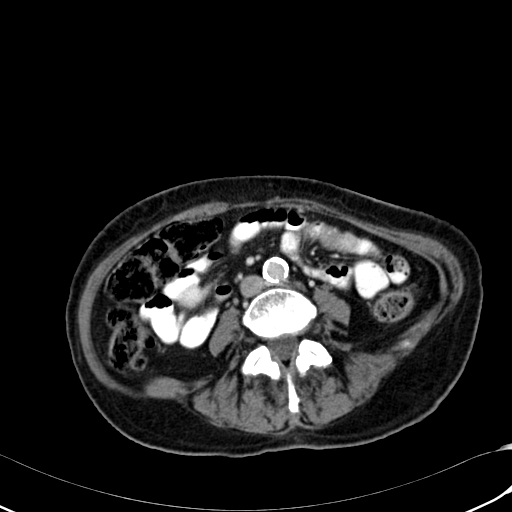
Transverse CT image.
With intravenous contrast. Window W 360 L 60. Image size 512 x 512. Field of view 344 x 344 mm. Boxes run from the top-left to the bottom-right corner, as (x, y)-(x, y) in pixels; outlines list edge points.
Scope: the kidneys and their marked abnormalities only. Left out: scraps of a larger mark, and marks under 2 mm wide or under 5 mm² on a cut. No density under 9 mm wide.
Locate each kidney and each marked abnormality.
The slice lies below the level of the kidneys, by less than 3 cm; no kidney tissue is cut.